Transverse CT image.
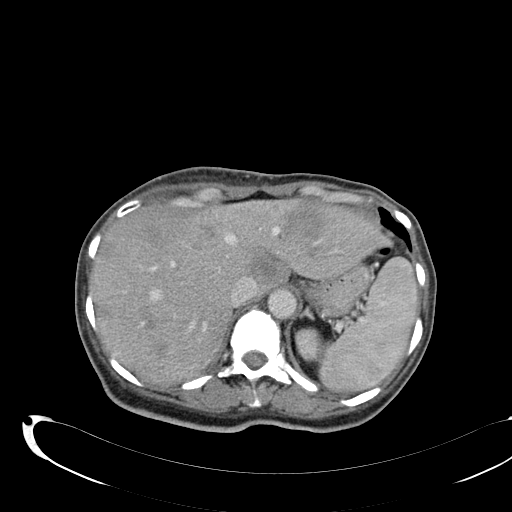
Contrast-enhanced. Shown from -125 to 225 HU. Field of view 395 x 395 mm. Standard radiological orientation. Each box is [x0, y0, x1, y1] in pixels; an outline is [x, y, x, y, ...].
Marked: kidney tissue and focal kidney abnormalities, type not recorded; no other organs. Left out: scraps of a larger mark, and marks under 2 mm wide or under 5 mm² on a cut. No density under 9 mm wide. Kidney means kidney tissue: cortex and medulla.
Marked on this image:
The right kidney is not seen on this cut. Left kidney tissue: outline [301, 331, 316, 331, 319, 336, 318, 340, 319, 347, 317, 351, 317, 355, 312, 360, 307, 361, 300, 356, 300, 352, 295, 343, 296, 334]; the slice crosses its upper third.
The left kidney shows no marked abnormality here.